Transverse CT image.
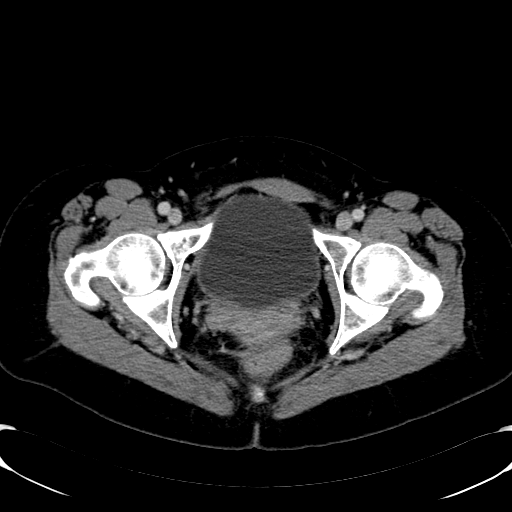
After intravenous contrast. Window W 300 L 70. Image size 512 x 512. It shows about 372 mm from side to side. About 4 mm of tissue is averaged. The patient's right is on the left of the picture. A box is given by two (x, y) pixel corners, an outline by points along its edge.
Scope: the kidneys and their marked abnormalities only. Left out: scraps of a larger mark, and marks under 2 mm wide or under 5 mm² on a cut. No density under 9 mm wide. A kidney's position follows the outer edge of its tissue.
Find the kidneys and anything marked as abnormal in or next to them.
No kidney is on this slice, which lies about 15 cm below the level of the kidneys.